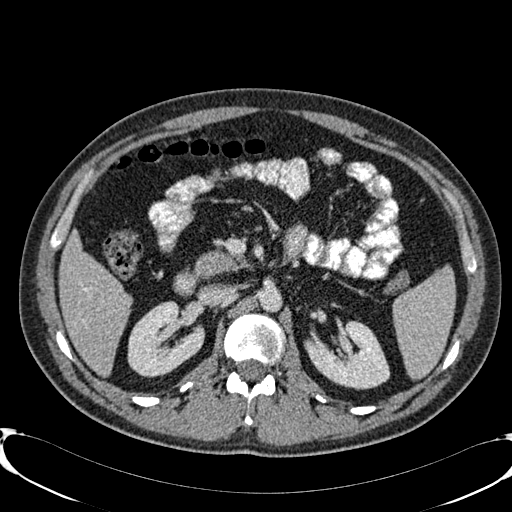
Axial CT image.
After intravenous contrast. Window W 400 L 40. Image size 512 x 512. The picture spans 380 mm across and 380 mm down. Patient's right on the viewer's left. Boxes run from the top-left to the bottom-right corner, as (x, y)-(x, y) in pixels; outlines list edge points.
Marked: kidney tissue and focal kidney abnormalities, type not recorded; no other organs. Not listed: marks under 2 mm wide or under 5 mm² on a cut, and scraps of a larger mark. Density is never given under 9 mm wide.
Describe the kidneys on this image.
The right renal parenchyma is at (126, 301)-(205, 378), at the level of its middle third. Left kidney (305, 320)-(392, 390), at the level of its middle third.
No focal abnormality is marked in either kidney on this image.